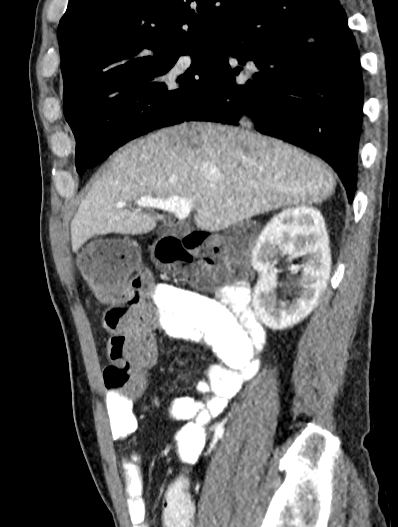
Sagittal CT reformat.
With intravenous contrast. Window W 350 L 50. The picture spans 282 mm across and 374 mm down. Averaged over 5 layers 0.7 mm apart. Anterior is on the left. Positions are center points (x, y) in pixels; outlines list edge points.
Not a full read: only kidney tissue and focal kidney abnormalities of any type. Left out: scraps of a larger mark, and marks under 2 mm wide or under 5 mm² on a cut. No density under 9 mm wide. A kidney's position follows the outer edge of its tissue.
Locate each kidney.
Right kidney tissue: outline (300, 205) (313, 207) (319, 211) (326, 224) (327, 239) (330, 246) (331, 265) (329, 282) (316, 306) (306, 318) (300, 323) (288, 329) (281, 331) (271, 330) (260, 321) (255, 313) (252, 302) (252, 294) (255, 290) (258, 280) (258, 272) (253, 265) (252, 260) (253, 250) (262, 230) (274, 216) (287, 208).
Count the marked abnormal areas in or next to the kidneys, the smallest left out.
Two.
25 mm focal lesion of the right kidney, outline (286, 267) (289, 267) (293, 272) (296, 272) (299, 270) (303, 271) (304, 272) (303, 277) (304, 280) (306, 281) (307, 279) (310, 279) (311, 282) (309, 284) (306, 283) (303, 284) (305, 290) (300, 292) (298, 296) (283, 296) (281, 290) (282, 289) (276, 283) (277, 272) (280, 268) (285, 268); attenuation near 20 HU, hypodense to the adjacent parenchyma (125 HU).
Focal lesion of the right kidney, 8 mm, at center (289, 300).